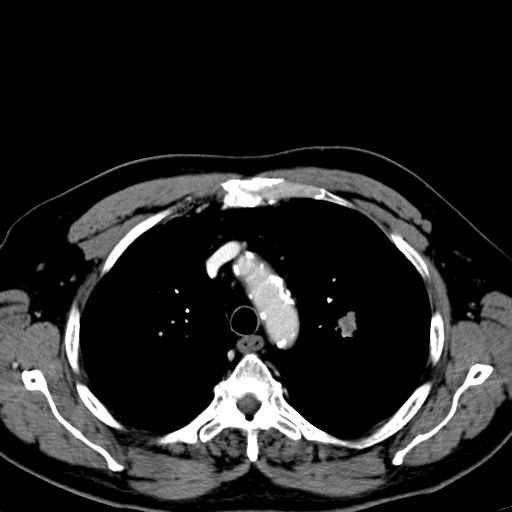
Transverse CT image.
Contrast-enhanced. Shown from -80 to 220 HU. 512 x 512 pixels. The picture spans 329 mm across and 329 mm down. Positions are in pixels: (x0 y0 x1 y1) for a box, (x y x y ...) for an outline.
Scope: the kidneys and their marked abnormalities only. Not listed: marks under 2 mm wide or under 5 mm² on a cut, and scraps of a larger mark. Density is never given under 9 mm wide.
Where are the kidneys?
The slice lies above the level of the kidneys, by roughly 17 cm; no kidney tissue is cut.
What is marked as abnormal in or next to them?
None.